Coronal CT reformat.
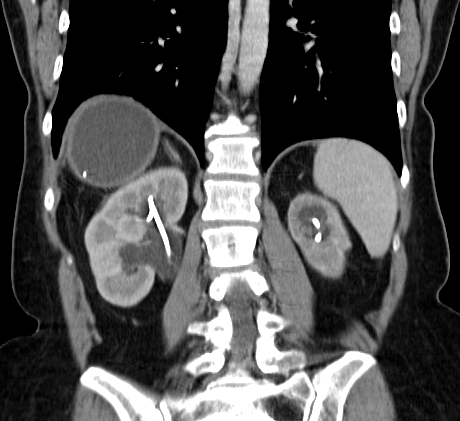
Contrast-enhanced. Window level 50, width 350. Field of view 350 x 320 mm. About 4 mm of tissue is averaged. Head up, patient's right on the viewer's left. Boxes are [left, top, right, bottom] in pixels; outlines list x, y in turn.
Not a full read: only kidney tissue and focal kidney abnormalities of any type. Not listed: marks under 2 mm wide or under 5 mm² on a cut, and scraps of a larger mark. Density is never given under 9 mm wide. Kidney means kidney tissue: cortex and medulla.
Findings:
Right kidney tissue: outline [162, 168, 175, 169, 185, 176, 188, 188, 188, 199, 184, 209, 184, 213, 176, 223, 171, 223, 168, 220, 167, 215, 163, 213, 163, 202, 160, 199, 150, 198, 139, 201, 139, 202, 142, 204, 139, 211, 136, 213, 136, 214, 141, 219, 145, 227, 145, 232, 138, 243, 128, 243, 122, 250, 121, 253, 123, 255, 123, 263, 124, 267, 129, 270, 133, 270, 137, 265, 141, 263, 151, 263, 154, 267, 155, 278, 151, 290, 137, 305, 117, 306, 105, 300, 97, 287, 93, 276, 93, 271, 90, 266, 89, 253, 85, 243, 86, 229, 102, 205, 113, 193, 139, 176]. Left kidney tissue: outline [305, 192, 322, 197, 333, 203, 337, 207, 347, 231, 350, 249, 343, 271, 336, 277, 328, 277, 320, 273, 309, 264, 298, 244, 293, 238, 290, 230, 288, 229, 289, 207, 298, 195].
No focal abnormality is marked in either kidney on this image.